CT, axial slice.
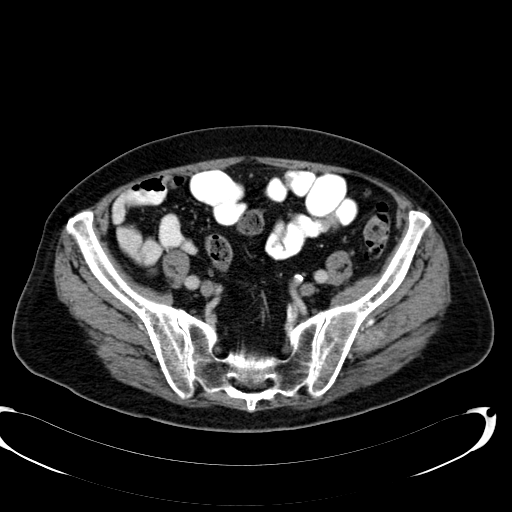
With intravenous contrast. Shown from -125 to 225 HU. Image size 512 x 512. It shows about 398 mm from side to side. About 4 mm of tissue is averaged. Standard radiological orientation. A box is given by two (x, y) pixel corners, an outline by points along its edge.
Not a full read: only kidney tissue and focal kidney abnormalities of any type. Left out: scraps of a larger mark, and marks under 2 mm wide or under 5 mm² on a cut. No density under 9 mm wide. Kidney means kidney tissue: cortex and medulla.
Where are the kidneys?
This slice is roughly 11 cm below the level of the kidneys and shows no kidney.
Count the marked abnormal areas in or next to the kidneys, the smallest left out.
None.